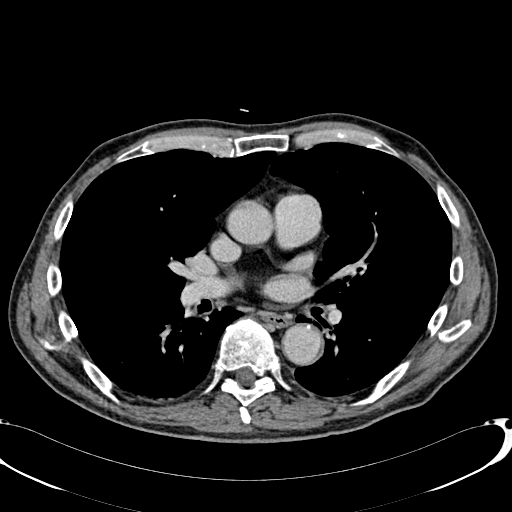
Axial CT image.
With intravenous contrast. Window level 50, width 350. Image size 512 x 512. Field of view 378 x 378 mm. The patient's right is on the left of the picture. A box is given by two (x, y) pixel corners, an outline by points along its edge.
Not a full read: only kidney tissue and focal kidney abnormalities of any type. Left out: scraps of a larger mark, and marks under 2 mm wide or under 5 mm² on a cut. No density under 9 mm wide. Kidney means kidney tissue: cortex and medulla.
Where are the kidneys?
This slice is about 15 cm above the level of the kidneys and shows no kidney.
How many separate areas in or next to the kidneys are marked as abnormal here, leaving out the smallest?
None.